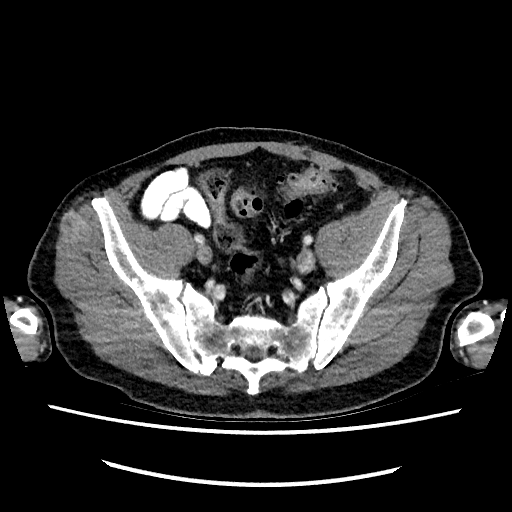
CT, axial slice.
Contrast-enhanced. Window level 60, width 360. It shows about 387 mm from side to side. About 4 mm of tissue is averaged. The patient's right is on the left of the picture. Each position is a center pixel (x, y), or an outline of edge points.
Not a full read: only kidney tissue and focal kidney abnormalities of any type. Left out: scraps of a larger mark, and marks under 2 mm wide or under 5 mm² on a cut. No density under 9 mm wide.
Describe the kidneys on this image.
This slice is roughly 12 cm below the level of the kidney and shows no kidney.